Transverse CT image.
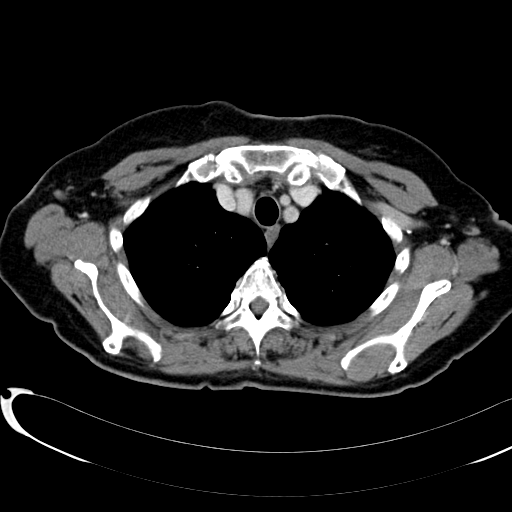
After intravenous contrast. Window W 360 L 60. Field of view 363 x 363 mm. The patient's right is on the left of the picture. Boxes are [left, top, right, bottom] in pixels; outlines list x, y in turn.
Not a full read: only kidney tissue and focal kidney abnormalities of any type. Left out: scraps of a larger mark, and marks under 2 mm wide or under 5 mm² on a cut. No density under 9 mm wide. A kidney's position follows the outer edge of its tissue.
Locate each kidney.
The slice lies above the level of the kidneys, by roughly 22 cm; no kidney tissue is cut.
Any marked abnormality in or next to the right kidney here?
No.
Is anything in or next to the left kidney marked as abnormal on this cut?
No.